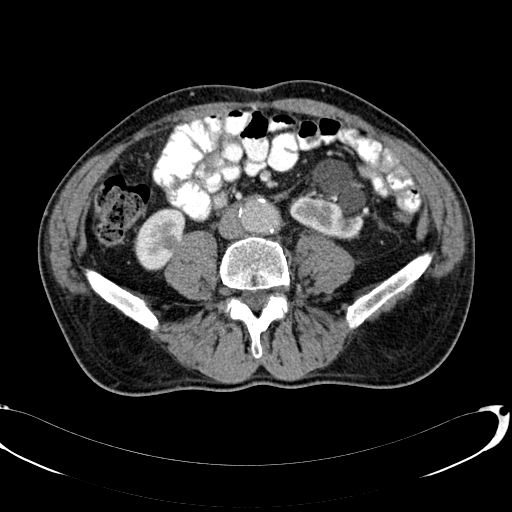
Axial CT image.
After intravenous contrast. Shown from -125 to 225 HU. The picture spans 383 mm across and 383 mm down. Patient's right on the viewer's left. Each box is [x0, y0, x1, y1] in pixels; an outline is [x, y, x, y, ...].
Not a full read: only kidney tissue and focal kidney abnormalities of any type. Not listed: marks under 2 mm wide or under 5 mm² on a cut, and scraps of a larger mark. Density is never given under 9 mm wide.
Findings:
Right kidney tissue: outline [165, 209, 174, 209, 183, 215, 183, 237, 179, 241, 175, 235, 170, 236, 164, 242, 164, 244, 165, 247, 170, 251, 175, 251, 174, 255, 168, 260, 168, 262, 162, 269, 147, 270, 139, 262, 138, 256, 136, 255, 136, 238, 138, 237, 139, 231, 144, 223, 147, 221, 147, 219, 149, 219, 158, 211], cut through its lower pole. The left renal parenchyma is at [289, 195, 365, 241]; the slice crosses its mid portion.
- Lesion of the right kidney, medial part, 12 by 11 mm, at [163, 234, 180, 252]; average density 55 HU, darker than the nearby kidney tissue (about 125 HU).
No lesion is recorded in the left kidney on this cut.